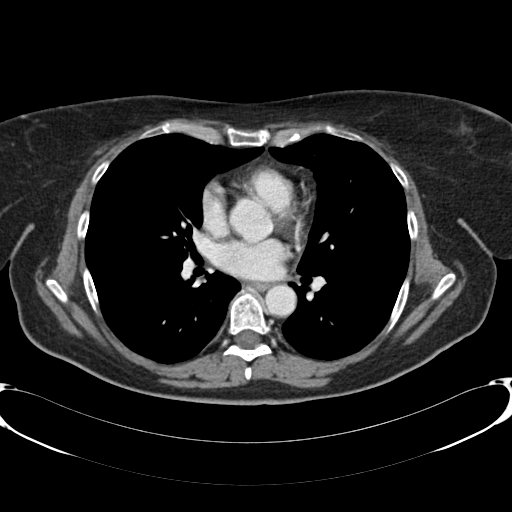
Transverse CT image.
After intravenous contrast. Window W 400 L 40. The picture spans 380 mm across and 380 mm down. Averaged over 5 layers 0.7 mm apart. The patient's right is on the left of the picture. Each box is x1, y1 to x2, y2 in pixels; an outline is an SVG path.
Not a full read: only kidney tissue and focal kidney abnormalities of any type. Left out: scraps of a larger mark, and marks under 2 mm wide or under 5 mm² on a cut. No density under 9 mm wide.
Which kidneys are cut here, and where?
This slice is about 13 cm above the level of the kidney and shows no kidney.
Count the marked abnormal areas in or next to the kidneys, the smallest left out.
None.